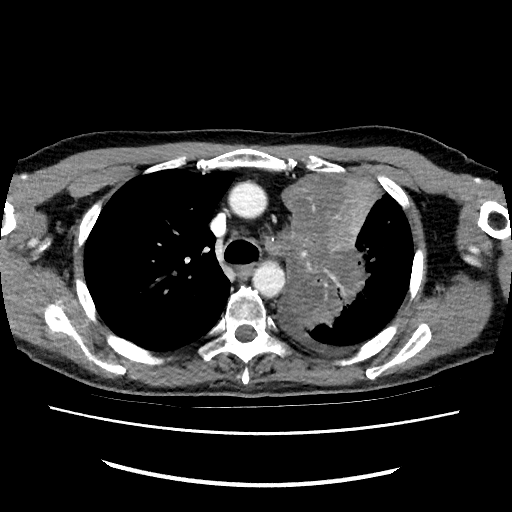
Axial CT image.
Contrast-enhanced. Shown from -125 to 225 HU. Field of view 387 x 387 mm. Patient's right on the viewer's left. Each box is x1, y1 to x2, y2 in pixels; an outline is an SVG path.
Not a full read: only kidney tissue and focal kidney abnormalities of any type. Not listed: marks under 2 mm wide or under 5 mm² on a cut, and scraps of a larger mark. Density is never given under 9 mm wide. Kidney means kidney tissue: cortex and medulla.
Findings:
This slice is about 20 cm above the level of the kidney and shows no kidney.